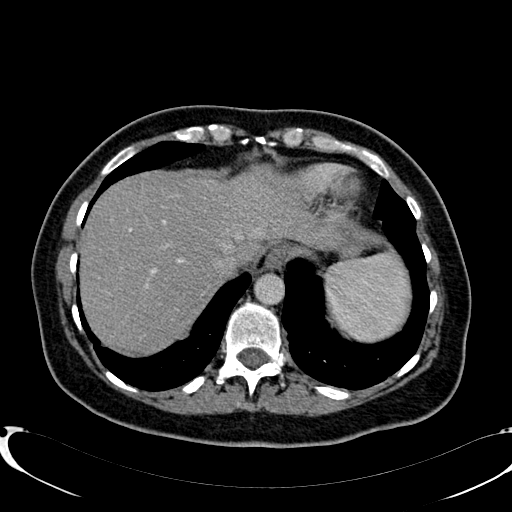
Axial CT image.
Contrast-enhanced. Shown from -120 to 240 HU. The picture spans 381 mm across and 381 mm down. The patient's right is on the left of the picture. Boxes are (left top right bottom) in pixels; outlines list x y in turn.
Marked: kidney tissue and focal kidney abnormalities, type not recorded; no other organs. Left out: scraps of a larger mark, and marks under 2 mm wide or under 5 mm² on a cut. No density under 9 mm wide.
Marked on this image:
This slice is roughly 3 cm above the level of the kidneys and shows no kidney.